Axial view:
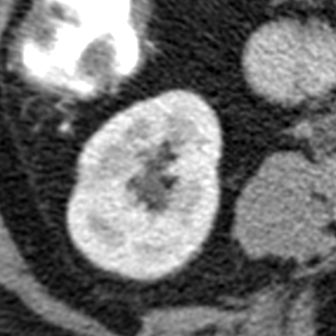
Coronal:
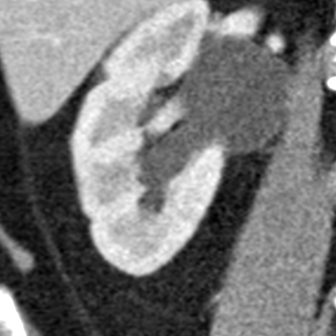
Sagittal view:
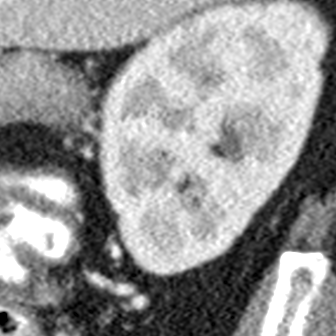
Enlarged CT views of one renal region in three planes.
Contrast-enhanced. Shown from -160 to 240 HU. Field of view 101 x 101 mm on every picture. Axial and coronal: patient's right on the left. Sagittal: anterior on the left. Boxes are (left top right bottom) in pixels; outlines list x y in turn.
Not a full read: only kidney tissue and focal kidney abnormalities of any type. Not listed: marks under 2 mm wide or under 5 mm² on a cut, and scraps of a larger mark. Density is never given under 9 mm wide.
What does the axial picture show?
Right kidney tissue: (64 87 226 283).
The right kidney shows no marked lesion here.
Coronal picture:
Right kidney tissue: (69 0 229 280).
No lesion is recorded in the right kidney on this cut.
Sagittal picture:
Right kidney tissue: (98 0 331 280).
No lesion is recorded in the right kidney on this cut.